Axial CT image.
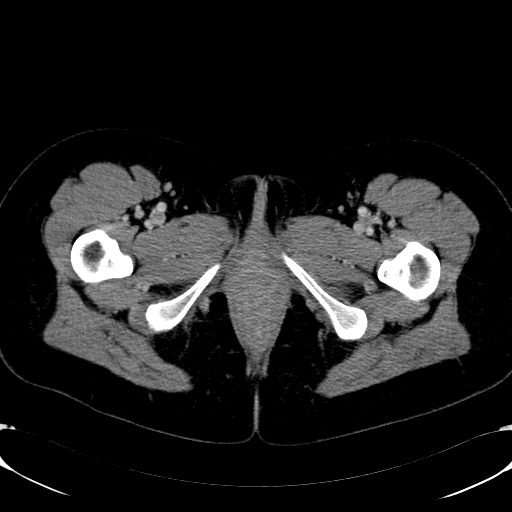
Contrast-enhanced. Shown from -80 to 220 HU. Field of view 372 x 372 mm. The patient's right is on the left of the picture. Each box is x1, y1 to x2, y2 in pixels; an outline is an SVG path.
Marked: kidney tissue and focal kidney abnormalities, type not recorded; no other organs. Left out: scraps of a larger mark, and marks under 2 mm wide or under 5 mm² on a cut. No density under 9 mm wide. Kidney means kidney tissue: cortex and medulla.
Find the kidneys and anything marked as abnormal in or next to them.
No kidney is on this slice, which lies roughly 21 cm below the level of the kidneys.